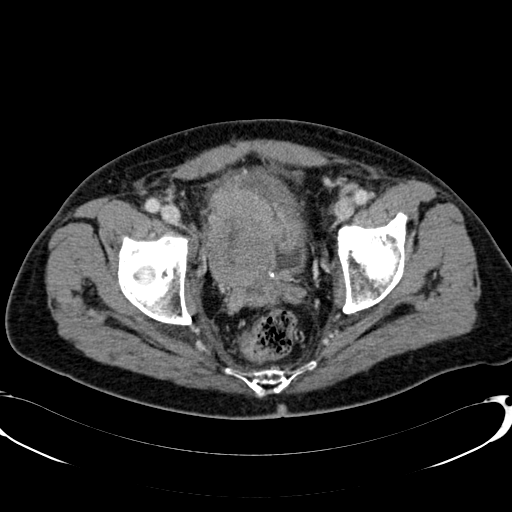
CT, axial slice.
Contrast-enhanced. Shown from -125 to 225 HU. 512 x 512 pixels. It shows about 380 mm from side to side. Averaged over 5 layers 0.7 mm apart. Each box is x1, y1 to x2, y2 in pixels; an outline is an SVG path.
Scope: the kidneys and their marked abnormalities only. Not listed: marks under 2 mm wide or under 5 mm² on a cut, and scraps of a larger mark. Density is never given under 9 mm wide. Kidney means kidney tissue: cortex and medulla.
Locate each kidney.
This slice is about 15 cm below the level of the kidneys and shows no kidney.
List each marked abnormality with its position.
None.